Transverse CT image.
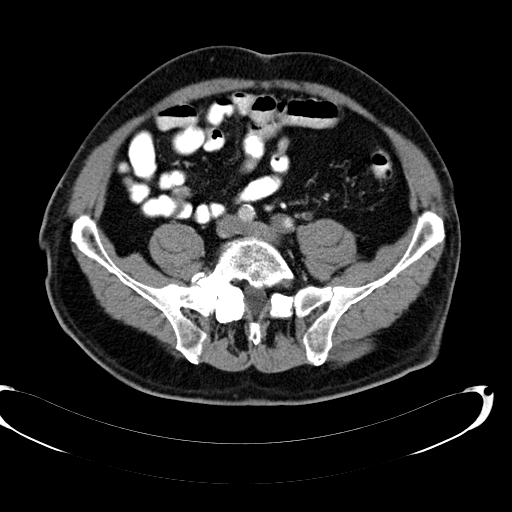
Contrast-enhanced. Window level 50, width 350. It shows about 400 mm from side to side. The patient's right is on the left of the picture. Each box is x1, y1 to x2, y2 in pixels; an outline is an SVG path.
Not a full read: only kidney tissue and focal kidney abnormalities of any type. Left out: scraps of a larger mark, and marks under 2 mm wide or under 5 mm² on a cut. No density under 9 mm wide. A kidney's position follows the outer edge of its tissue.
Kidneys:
This slice is roughly 6 cm below the level of the kidney and shows no kidney.